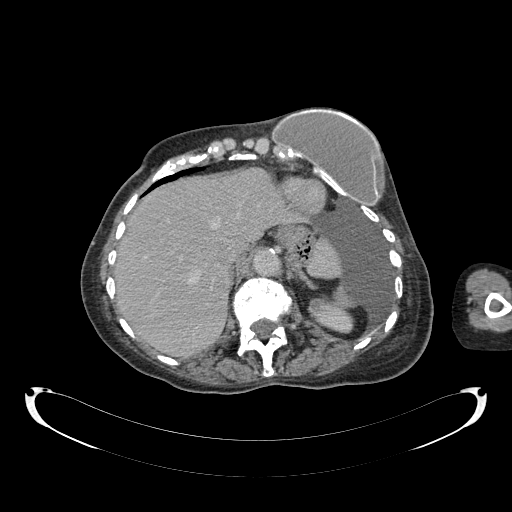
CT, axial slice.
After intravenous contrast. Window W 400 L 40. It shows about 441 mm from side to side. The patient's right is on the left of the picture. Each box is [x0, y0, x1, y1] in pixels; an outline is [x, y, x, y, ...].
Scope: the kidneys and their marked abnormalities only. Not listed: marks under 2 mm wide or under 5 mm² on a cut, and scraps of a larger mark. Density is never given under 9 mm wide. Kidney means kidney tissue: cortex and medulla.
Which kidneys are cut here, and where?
No right kidney on this image. Left kidney [306, 297, 357, 335], cut through its upper third.
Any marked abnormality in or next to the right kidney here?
No.
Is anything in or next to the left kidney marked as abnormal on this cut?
Yes. The left kidney has an abnormality of 0.9 x 0.6 cm, anteromedial part, at [311, 299, 321, 311].